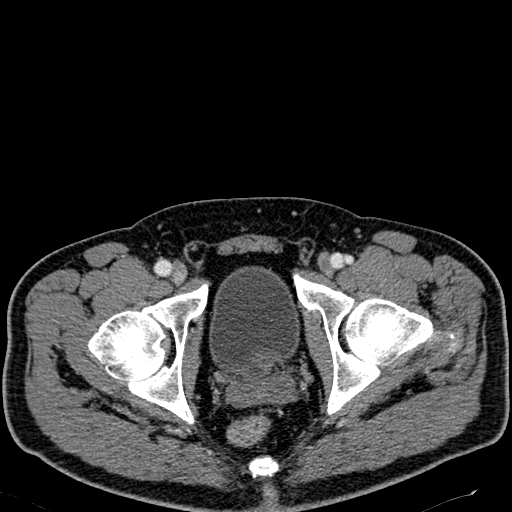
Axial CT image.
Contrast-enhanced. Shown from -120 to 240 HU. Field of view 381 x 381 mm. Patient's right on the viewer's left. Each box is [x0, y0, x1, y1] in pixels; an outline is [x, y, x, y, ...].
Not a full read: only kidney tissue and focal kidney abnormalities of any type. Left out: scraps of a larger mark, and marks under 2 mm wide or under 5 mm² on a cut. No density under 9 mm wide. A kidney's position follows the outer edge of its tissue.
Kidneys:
This slice is roughly 20 cm below the level of the kidneys and shows no kidney.